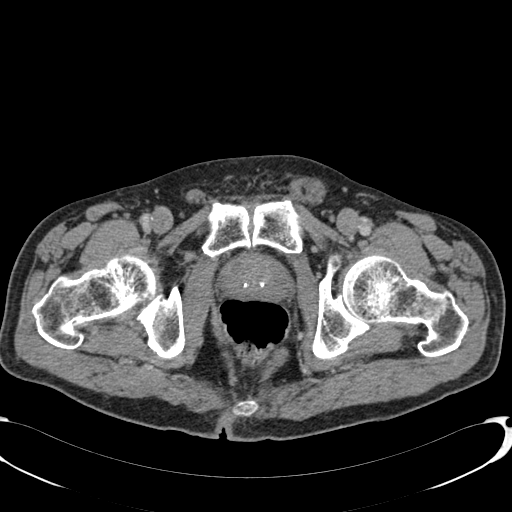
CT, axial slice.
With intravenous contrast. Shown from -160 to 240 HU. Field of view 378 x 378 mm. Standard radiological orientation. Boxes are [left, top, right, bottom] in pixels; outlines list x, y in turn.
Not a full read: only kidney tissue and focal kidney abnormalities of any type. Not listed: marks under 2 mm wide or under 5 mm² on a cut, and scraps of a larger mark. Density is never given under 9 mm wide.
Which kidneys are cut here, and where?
The slice lies below the level of the kidneys, by about 16 cm; no kidney tissue is cut.
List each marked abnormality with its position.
None.